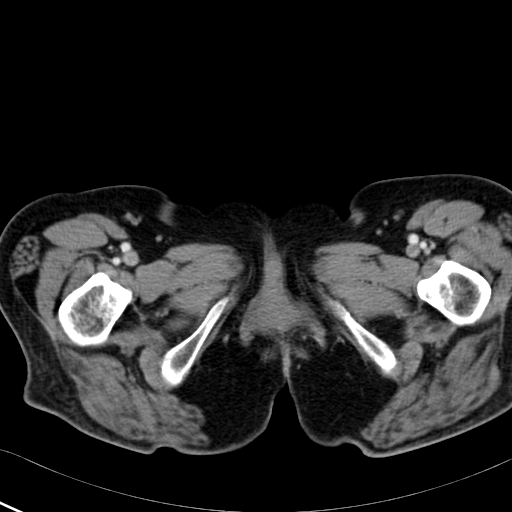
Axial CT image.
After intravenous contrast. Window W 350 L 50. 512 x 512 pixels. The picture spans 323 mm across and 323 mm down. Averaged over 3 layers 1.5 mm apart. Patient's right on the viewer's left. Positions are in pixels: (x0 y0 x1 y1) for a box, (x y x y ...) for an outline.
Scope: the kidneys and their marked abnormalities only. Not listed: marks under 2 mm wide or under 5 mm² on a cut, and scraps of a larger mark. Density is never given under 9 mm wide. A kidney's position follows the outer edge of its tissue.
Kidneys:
The slice lies below the level of the kidneys, by about 21 cm; no kidney tissue is cut.